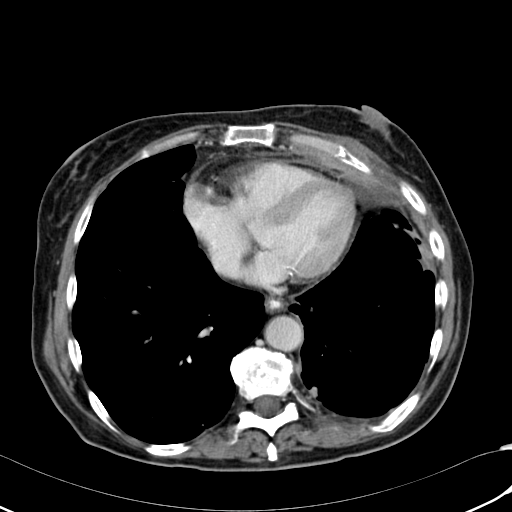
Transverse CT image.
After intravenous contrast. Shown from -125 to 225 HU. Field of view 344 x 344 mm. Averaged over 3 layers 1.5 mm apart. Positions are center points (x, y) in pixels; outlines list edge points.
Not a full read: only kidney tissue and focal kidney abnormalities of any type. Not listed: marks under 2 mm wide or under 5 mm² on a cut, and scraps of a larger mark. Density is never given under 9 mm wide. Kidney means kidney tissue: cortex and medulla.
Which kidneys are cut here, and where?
The slice lies above the level of the kidneys, by about 7 cm; no kidney tissue is cut.
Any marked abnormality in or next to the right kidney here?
No.
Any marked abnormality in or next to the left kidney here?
No.